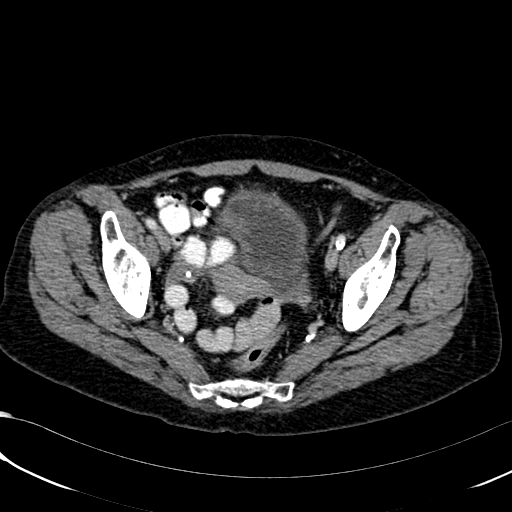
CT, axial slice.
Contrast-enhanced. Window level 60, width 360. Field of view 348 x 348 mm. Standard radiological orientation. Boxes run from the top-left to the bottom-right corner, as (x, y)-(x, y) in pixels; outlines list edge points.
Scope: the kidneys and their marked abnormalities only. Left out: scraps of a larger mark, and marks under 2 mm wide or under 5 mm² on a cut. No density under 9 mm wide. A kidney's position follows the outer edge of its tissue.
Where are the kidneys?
No kidney is on this slice, which lies about 12 cm below the level of the kidneys.
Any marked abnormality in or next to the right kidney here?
No.
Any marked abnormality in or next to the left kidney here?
No.